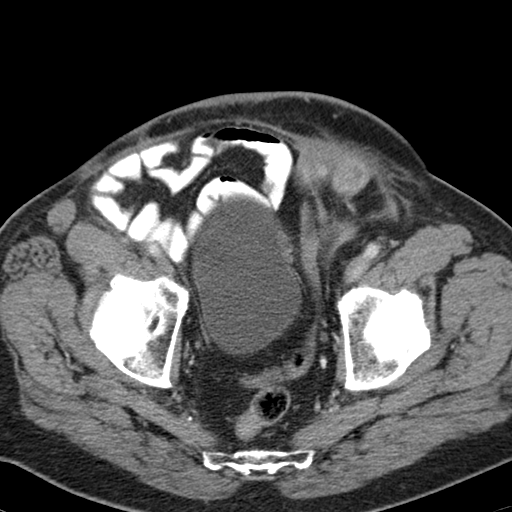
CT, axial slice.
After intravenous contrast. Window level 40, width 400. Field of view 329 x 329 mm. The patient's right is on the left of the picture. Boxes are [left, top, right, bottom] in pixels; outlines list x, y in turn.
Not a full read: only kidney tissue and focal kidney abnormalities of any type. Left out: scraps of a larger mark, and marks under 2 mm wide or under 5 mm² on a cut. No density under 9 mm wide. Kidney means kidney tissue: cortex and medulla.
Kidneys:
This slice is about 13 cm below the level of the kidneys and shows no kidney.